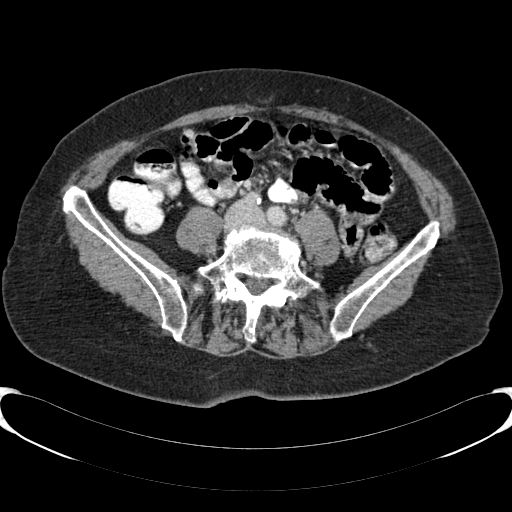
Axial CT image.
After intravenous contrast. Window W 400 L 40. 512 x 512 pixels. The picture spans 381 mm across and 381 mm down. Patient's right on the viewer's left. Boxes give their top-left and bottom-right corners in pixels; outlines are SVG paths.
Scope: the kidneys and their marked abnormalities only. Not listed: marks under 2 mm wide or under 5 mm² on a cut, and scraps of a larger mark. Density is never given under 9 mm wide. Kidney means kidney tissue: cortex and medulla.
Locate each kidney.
This slice is less than 3 cm below the level of the kidneys and shows no kidney.
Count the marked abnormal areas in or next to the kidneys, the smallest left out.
None.